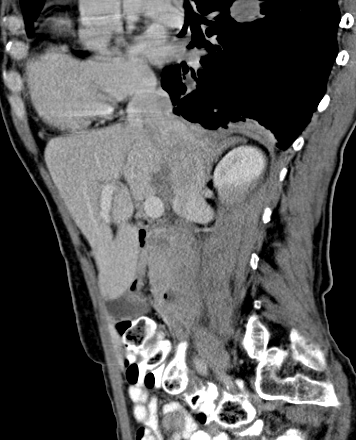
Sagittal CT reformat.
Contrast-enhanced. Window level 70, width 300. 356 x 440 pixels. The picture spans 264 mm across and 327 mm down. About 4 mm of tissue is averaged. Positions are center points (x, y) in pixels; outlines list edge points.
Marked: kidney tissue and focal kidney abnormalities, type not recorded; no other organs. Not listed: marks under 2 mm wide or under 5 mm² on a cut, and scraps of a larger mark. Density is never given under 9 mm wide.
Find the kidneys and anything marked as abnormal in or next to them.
Right kidney tissue: outline (243, 146) (256, 148) (263, 153) (266, 158) (266, 169) (263, 176) (257, 183) (253, 184) (248, 189) (217, 189) (215, 187) (213, 177) (218, 164) (233, 149).